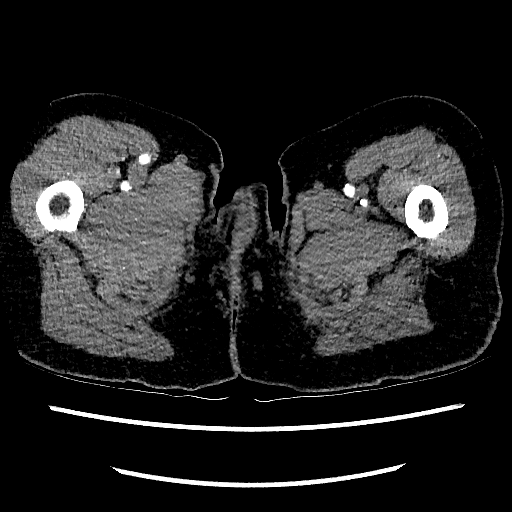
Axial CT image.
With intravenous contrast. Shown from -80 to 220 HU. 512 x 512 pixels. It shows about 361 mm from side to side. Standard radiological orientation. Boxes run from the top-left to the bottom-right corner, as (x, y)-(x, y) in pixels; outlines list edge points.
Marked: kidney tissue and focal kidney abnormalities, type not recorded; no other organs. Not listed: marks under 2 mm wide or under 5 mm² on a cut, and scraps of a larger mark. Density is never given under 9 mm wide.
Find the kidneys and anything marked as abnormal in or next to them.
This slice is about 21 cm below the level of the kidneys and shows no kidney.